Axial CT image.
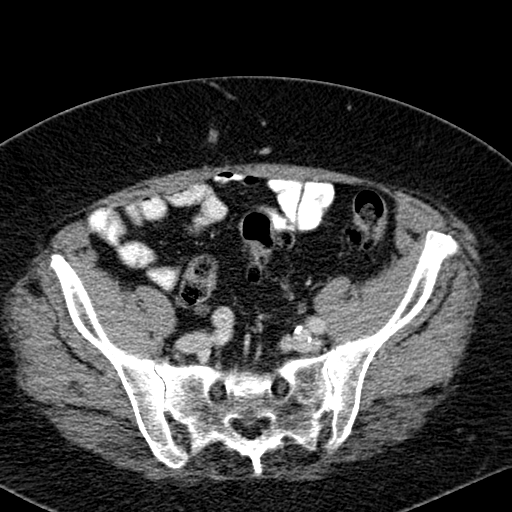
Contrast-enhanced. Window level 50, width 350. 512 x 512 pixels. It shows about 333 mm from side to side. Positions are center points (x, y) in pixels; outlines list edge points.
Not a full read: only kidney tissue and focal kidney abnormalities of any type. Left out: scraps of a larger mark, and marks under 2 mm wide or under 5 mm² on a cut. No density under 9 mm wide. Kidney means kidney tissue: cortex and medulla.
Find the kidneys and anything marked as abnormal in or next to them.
No kidney is on this slice, which lies about 8 cm below the level of the kidneys.